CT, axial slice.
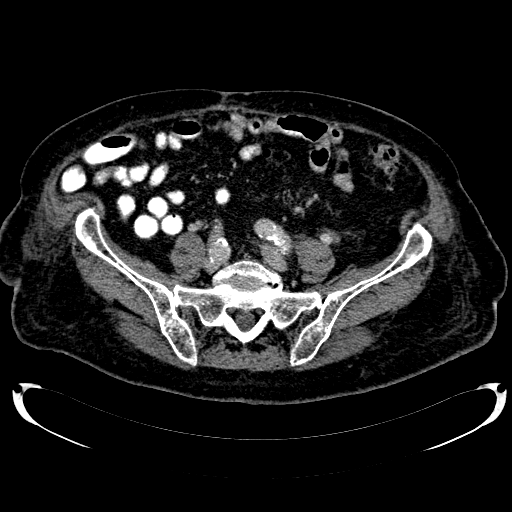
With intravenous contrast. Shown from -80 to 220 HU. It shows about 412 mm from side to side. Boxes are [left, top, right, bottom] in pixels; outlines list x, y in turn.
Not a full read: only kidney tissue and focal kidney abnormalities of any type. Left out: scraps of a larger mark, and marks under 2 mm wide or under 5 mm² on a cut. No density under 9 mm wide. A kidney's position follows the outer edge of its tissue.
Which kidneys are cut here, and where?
No kidney is on this slice, which lies roughly 6 cm below the level of the kidneys.
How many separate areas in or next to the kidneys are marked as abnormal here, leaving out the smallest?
None.